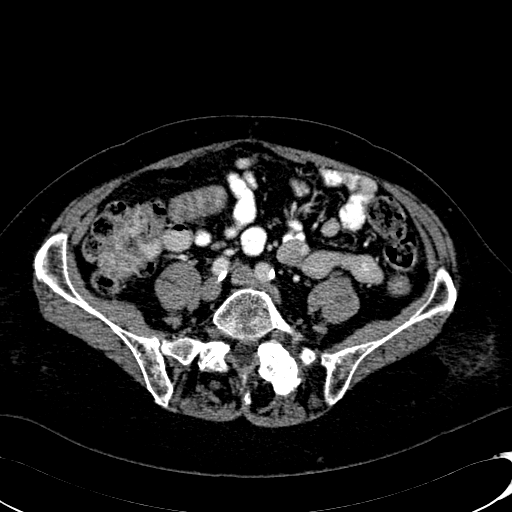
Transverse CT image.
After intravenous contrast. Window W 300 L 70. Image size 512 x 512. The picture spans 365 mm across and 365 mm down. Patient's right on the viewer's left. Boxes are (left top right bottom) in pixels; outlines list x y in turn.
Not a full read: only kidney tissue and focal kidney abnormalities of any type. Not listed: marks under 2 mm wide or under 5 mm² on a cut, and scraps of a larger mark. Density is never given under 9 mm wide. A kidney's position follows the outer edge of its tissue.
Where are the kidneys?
This slice is about 3 cm below the level of the kidneys and shows no kidney.
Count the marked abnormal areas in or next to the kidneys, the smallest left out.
None.